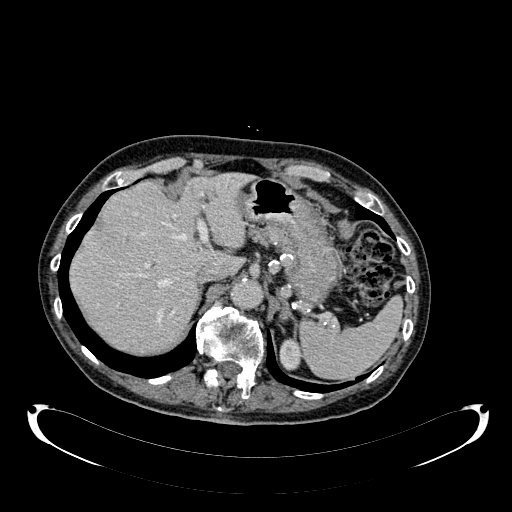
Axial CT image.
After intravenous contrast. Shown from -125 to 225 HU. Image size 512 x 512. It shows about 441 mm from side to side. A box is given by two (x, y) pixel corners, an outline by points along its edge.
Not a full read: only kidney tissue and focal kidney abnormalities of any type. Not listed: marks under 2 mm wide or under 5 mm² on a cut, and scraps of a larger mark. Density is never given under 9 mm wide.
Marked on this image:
No right kidney on this image. The left renal parenchyma is at (278, 337)-(302, 372); the slice crosses its upper third.
The left kidney shows no marked abnormality here.